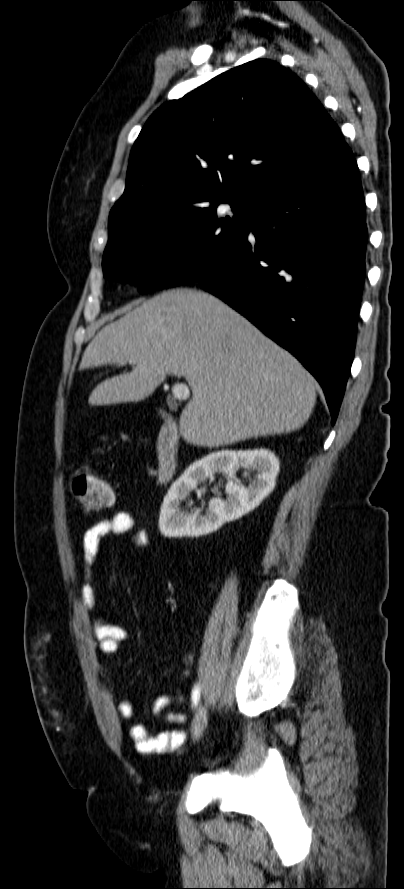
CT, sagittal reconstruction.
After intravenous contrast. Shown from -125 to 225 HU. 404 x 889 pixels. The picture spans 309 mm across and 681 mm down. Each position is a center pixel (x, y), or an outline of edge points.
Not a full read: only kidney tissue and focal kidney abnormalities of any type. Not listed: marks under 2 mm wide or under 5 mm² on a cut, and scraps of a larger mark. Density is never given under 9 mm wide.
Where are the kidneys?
Right kidney tissue: outline (259, 448) (267, 449) (277, 455) (279, 461) (275, 488) (261, 505) (241, 519) (227, 523) (216, 531) (206, 535) (199, 537) (172, 538) (166, 537) (162, 534) (159, 518) (161, 514) (161, 507) (164, 496) (176, 480) (193, 462) (215, 451) (248, 451).
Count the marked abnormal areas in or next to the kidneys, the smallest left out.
None.
The right kidney shows no marked focal abnormality here.